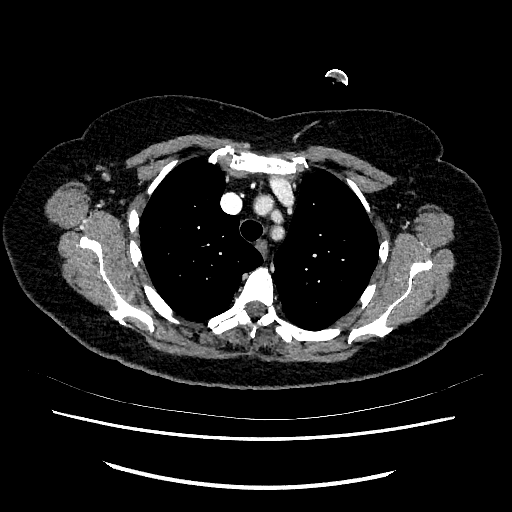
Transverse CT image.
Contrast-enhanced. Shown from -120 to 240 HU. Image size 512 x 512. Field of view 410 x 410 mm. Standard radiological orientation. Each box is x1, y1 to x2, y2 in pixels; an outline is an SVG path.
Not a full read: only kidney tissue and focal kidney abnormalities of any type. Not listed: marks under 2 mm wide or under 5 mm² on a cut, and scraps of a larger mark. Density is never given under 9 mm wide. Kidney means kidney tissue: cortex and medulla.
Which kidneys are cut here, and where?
No kidney is on this slice, which lies roughly 19 cm above the level of the kidneys.
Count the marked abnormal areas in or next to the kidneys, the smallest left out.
None.